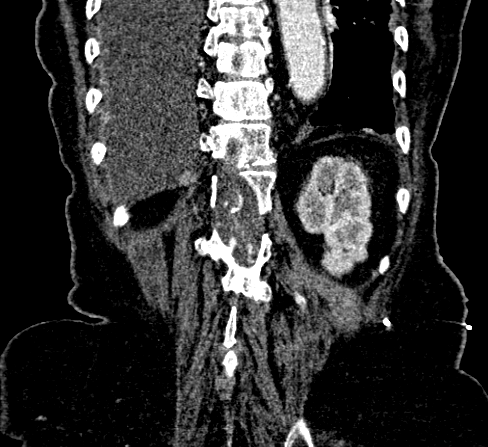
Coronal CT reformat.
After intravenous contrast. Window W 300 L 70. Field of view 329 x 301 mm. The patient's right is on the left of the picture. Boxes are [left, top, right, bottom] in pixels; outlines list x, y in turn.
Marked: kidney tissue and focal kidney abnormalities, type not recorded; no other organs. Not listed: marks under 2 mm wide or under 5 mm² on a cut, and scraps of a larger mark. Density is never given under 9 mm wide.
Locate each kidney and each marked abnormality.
The right kidney is not seen on this cut. The left renal parenchyma is at [295, 155, 374, 279].
No focal abnormality is marked in the left kidney on this image.